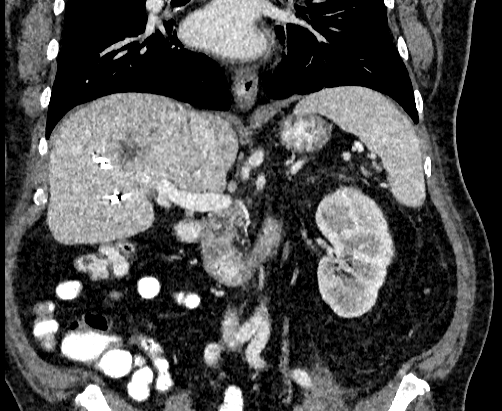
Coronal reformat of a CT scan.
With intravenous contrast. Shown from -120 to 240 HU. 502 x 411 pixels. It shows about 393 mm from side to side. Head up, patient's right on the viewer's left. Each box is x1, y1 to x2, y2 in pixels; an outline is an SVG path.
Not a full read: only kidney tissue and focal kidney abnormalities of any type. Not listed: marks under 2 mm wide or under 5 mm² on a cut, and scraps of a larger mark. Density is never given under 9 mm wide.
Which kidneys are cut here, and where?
The right kidney is not seen on this cut. Left kidney tissue: outline M340 191L358 192L369 198L380 209L387 226L386 231L389 235L392 247V256L390 262L386 267L384 281L380 286L372 307L363 314L350 318L341 317L334 312L332 307L320 293V285L318 280V267L320 266L322 258L333 254L331 250L334 247V246L327 240L328 237L319 228L316 219L317 212L321 203L327 196L335 194Z.
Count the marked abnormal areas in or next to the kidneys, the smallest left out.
None.
No focal lesion is recorded in the left kidney on this cut.